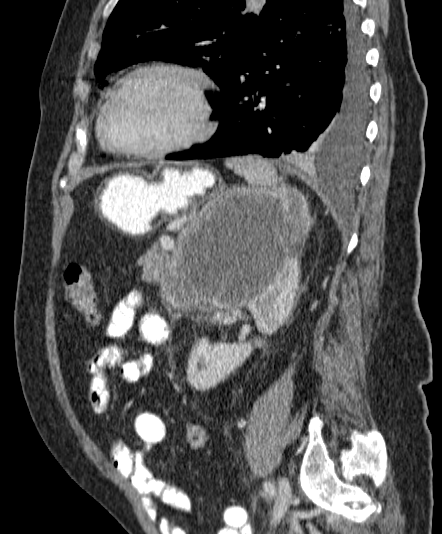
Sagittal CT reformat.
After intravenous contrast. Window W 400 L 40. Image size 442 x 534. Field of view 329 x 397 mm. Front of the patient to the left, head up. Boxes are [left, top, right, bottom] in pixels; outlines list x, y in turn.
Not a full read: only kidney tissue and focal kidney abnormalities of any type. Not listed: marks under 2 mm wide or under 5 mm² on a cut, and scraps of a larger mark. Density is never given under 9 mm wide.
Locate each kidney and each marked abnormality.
Left kidney tissue: in two parts, outline [198, 341, 209, 341, 214, 345, 218, 345, 220, 343, 229, 343, 231, 345, 233, 343, 238, 343, 243, 341, 245, 343, 251, 343, 252, 349, 249, 355, 227, 377, 225, 377, 216, 385, 209, 389, 194, 389, 188, 381, 188, 363, 189, 357] and outline [289, 258, 299, 259, 298, 288, 295, 291, 295, 296, 291, 305, 290, 312, 284, 323, 274, 333, 265, 335, 261, 333, 257, 328, 255, 320, 248, 308, 248, 302, 256, 298, 270, 287, 274, 280, 282, 271].
13.0 x 7.8 cm mass next to the left kidney, outline [241, 185, 251, 185, 254, 187, 278, 187, 281, 185, 286, 185, 289, 187, 294, 187, 304, 198, 308, 206, 310, 218, 301, 238, 288, 251, 282, 272, 277, 277, 270, 288, 254, 300, 250, 300, 243, 308, 238, 310, 222, 310, 204, 316, 187, 316, 192, 314, 182, 312, 179, 310, 169, 310, 172, 307, 161, 298, 160, 286, 178, 241, 178, 238, 193, 216, 196, 216, 207, 202]; more likely arising from the adrenal gland than from the kidney; about 30 HU inside, darker than the nearby kidney tissue (about 95 HU). Focal lesion of the left kidney, anterior part, 0.8 x 0.7 cm, at [195, 358, 207, 370]. Left renal focal lesion, at [261, 340, 270, 348]; only its edge is cut here.
Impression: two marked focal lesions and a mass next to the left kidney on this image.